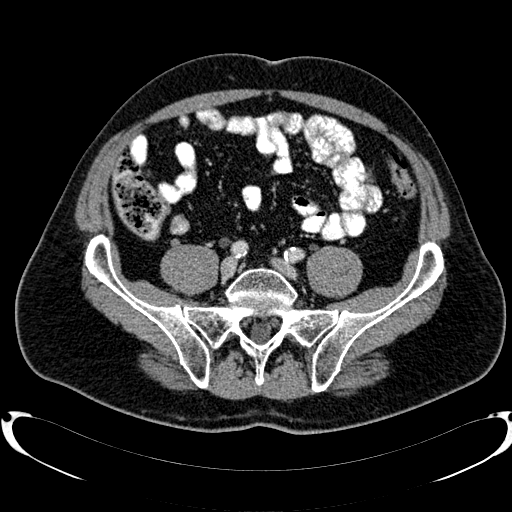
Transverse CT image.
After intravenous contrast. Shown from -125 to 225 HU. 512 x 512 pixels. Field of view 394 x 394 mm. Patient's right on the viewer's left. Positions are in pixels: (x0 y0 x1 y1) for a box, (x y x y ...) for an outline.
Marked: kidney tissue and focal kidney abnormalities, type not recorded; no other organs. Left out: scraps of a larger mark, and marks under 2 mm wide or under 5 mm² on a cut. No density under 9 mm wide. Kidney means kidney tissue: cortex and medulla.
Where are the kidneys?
No kidney is on this slice, which lies about 6 cm below the level of the kidneys.
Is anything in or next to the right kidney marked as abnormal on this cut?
No.
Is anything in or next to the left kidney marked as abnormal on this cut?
No.